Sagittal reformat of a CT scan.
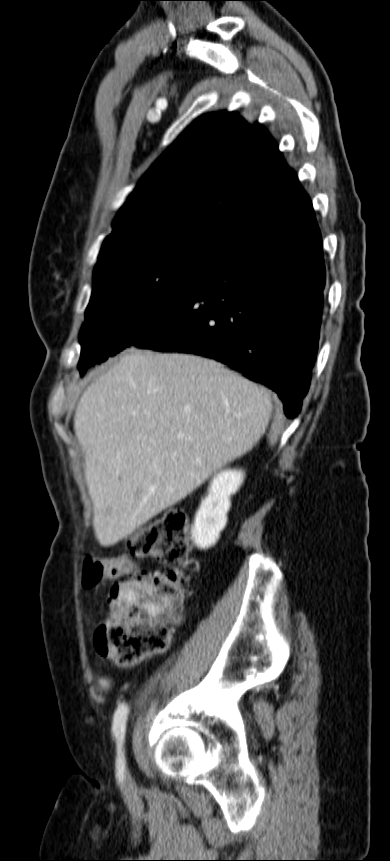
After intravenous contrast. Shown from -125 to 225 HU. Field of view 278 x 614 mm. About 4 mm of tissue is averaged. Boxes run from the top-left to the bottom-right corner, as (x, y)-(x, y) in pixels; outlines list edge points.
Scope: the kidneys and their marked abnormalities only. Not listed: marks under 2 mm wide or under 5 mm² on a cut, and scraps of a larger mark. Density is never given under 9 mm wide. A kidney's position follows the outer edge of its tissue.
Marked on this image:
Right kidney tissue: outline (227, 469) (242, 471) (243, 481) (230, 499) (230, 508) (227, 514) (226, 525) (217, 541) (209, 547) (198, 547) (194, 544) (191, 539) (191, 530) (195, 521) (196, 514) (202, 501) (208, 493) (209, 486) (213, 478) (219, 472).